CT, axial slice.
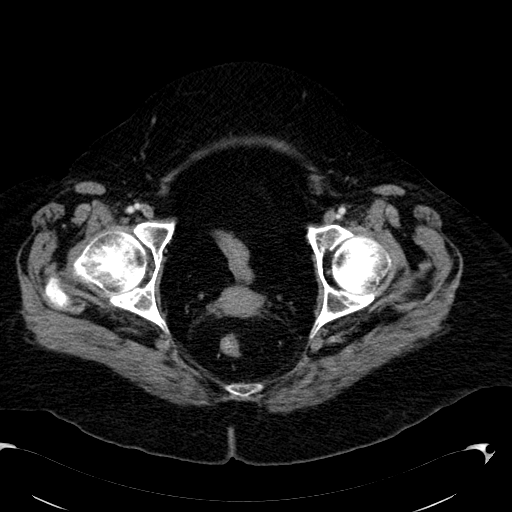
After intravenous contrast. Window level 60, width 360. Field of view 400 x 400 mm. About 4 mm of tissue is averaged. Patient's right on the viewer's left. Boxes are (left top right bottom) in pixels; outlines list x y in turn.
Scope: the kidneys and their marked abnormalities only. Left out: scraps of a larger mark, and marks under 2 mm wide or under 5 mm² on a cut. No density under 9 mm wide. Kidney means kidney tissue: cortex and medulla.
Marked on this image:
The slice lies below the level of the kidneys, by roughly 17 cm; no kidney tissue is cut.